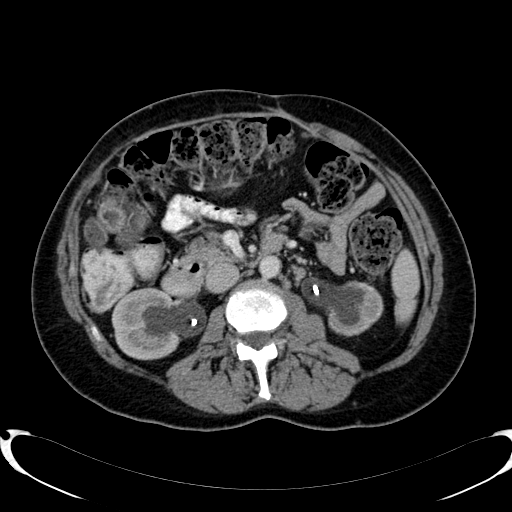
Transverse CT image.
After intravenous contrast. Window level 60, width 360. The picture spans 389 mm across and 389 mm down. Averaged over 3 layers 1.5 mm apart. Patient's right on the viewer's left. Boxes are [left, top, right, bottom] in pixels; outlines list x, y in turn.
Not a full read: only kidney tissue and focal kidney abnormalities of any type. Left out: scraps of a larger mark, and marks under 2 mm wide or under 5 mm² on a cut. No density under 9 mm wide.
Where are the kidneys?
Right kidney [110, 286, 181, 362]. The left renal parenchyma is at [326, 279, 385, 339].
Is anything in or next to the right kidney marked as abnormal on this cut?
No. No focal abnormality is marked in the right kidney on this image.
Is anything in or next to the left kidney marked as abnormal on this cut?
No. No focal lesion is recorded in the left kidney on this cut.